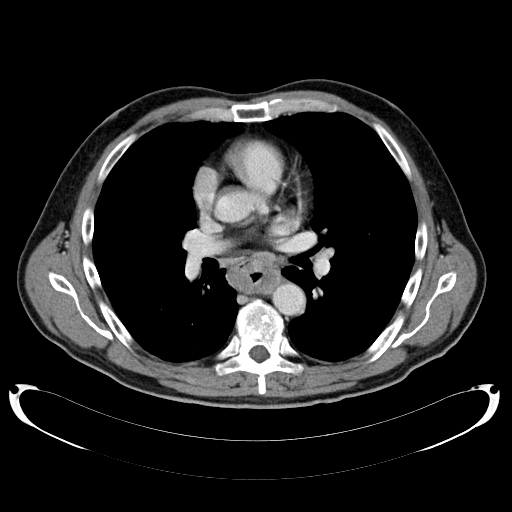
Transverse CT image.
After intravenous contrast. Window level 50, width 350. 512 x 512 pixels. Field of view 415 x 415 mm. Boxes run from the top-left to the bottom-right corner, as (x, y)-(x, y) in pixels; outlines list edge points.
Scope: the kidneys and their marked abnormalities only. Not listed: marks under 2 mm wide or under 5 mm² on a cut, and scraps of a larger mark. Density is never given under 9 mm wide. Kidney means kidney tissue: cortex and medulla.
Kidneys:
The slice lies above the level of the kidneys, by roughly 13 cm; no kidney tissue is cut.